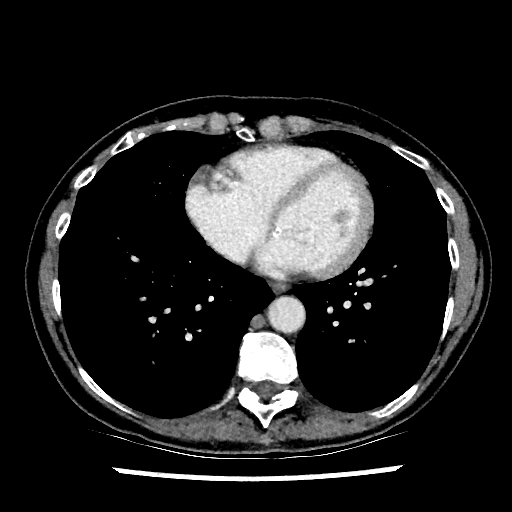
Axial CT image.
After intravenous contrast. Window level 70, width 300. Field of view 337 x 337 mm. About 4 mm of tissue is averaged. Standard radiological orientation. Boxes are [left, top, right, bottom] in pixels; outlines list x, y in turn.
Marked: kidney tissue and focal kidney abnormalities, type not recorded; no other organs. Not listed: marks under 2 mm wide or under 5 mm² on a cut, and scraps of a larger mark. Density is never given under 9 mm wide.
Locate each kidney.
The slice lies above the level of the kidneys, by about 8 cm; no kidney tissue is cut.
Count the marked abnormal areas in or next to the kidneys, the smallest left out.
None.